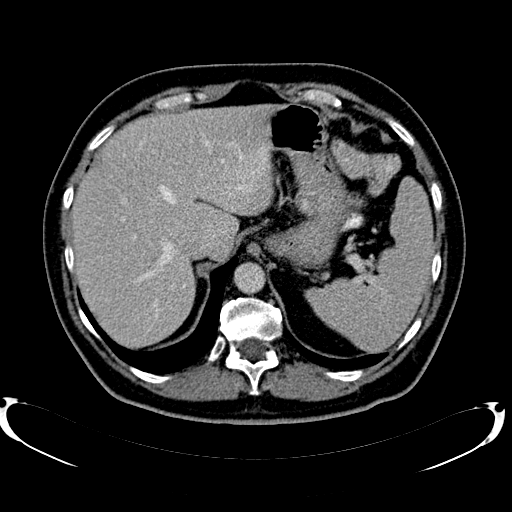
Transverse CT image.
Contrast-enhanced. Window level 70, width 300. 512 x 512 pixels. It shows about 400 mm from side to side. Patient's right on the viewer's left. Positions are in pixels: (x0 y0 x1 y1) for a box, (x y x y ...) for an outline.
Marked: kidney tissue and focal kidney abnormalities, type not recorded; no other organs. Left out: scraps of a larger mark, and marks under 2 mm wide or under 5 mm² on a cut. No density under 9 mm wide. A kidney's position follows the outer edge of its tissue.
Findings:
This slice is less than 3 cm above the level of the kidneys and shows no kidney.